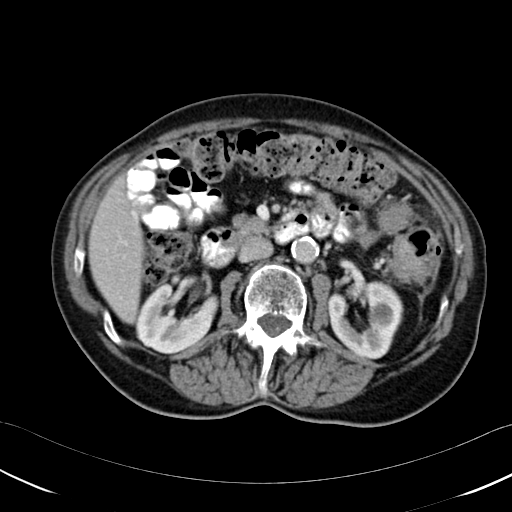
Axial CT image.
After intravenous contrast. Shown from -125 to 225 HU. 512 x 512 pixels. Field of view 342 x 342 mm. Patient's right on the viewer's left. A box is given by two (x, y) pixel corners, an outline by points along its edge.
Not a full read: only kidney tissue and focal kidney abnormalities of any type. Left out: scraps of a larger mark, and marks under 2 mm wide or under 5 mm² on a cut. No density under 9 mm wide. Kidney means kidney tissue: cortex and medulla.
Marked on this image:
Right kidney tissue: outline (162, 284) (168, 284) (171, 287) (171, 298) (169, 299) (170, 299) (165, 310) (163, 311) (163, 313) (166, 316) (173, 319) (186, 319) (187, 317) (197, 313) (210, 296) (216, 296) (217, 298) (217, 310) (214, 314) (213, 320) (211, 321) (210, 329) (208, 330) (205, 337) (203, 337) (198, 343) (194, 344) (193, 346) (188, 347) (187, 349) (182, 350) (181, 352) (173, 353) (172, 355) (165, 355) (164, 353) (156, 351) (155, 349) (150, 349) (149, 347) (145, 346) (138, 338) (139, 313) (141, 312) (142, 307) (144, 306) (147, 299), cut through its middle third. Left kidney tissue: outline (374, 282) (386, 286) (399, 298) (402, 306) (402, 318) (396, 328) (389, 348) (384, 353) (385, 355) (382, 355) (380, 359) (372, 360) (353, 352) (339, 340) (331, 325) (330, 300) (334, 296) (345, 298) (347, 302) (346, 317) (349, 324) (353, 328) (359, 330) (367, 325) (366, 307) (369, 304) (361, 289) (367, 284).
- Lesion of the left kidney, anterolateral part, 14 mm, at (372, 301)-(394, 320); mean about 30 HU, darker than the nearby kidney tissue (about 130 HU).
The right kidney shows no marked lesion here.